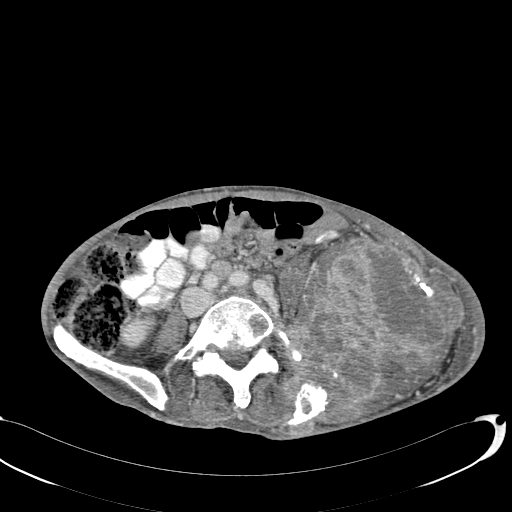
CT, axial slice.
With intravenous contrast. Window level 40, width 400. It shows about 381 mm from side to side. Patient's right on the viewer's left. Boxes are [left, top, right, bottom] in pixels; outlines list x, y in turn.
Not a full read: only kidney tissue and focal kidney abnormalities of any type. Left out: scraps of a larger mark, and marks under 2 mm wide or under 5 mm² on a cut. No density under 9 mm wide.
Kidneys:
Right kidney [122, 319, 153, 348]; the slice crosses its lower pole. The left kidney is not seen on this cut.
No focal abnormality is marked in the right kidney on this image.